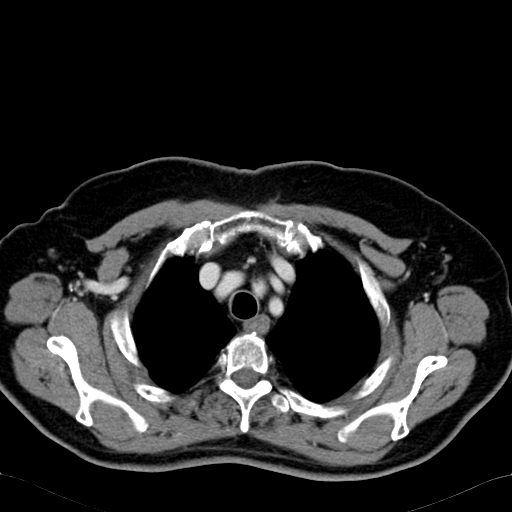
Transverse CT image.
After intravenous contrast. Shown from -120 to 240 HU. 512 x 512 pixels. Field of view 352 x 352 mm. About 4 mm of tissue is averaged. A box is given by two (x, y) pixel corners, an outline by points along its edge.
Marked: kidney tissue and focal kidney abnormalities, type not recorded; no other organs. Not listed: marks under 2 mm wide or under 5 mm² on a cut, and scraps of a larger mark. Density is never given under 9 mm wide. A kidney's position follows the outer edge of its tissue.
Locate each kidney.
This slice is about 22 cm above the level of the kidney and shows no kidney.
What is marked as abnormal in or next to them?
None.